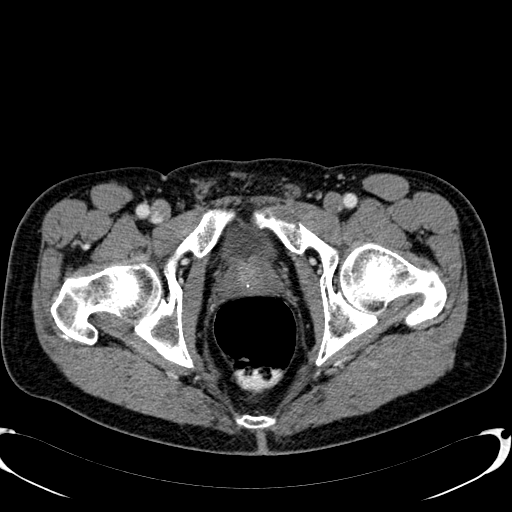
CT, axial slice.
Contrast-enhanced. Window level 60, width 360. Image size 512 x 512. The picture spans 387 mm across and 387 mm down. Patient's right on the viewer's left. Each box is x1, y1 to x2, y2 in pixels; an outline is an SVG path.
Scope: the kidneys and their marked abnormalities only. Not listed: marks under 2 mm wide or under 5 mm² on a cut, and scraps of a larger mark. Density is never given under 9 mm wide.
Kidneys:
The slice lies below the level of the kidney, by about 23 cm; no kidney tissue is cut.